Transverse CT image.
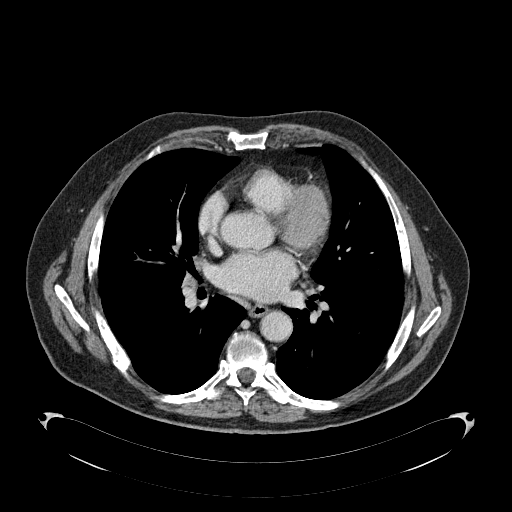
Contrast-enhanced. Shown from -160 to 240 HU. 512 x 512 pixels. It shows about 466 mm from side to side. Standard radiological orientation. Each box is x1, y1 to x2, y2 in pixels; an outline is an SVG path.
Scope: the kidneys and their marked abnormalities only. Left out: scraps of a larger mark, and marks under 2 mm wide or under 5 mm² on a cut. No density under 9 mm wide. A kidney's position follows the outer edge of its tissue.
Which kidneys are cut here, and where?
No kidney is on this slice, which lies about 16 cm above the level of the kidneys.
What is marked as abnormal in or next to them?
None.